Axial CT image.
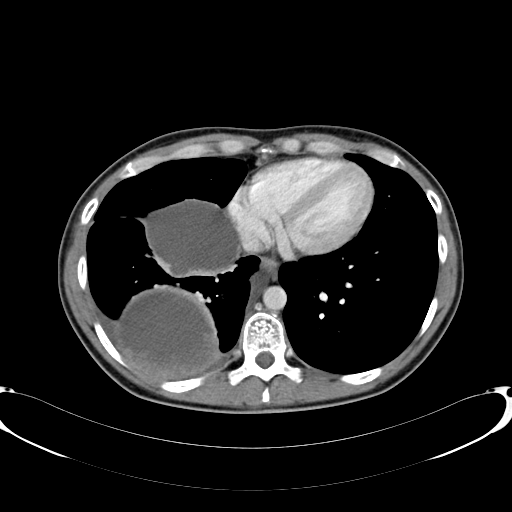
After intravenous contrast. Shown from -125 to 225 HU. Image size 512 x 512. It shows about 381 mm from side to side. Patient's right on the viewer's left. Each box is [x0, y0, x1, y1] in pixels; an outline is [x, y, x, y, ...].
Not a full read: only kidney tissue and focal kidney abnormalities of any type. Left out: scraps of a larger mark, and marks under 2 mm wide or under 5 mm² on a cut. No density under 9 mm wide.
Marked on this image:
This slice is roughly 6 cm above the level of the kidneys and shows no kidney.